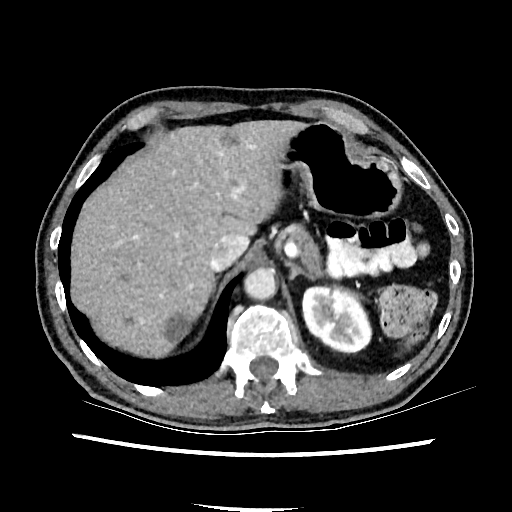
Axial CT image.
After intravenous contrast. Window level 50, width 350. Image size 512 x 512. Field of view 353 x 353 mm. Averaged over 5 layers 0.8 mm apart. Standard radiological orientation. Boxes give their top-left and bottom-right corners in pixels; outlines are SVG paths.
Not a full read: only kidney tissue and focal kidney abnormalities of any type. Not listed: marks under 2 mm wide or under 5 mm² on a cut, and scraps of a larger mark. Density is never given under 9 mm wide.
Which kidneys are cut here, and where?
The right kidney is not seen on this cut. Left kidney tissue: outline M310 287H329L330 296L333 293V290L336 289L340 292L351 294L361 303L364 311L367 313L368 322L370 323L371 328L370 341L363 350L355 353H346L334 350L333 348L326 345L320 338L313 335L309 331L306 325L305 313L303 312L302 302L306 290Z; the slice crosses its upper pole.
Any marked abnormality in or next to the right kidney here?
No.
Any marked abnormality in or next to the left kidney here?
Yes. Abnormality of the left kidney, at x1=328 y1=289 x2=334 y2=297; smaller than 5 mm in this plane.